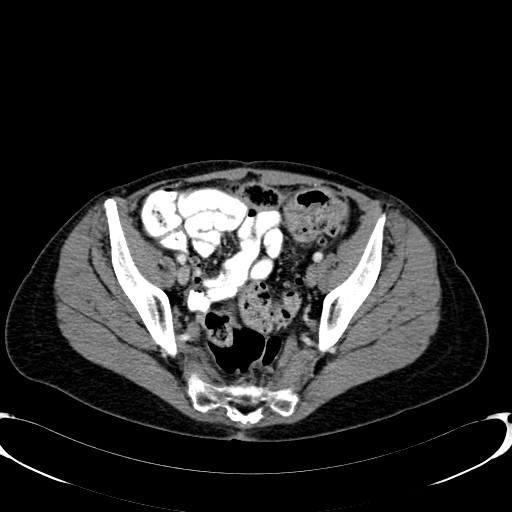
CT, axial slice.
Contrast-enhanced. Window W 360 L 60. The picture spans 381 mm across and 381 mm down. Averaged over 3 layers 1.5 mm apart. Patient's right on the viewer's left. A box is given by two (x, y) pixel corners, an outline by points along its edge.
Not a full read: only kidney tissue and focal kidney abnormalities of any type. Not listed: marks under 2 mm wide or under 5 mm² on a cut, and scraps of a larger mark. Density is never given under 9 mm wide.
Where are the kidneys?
This slice is roughly 12 cm below the level of the kidneys and shows no kidney.
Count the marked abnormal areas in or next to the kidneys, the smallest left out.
None.